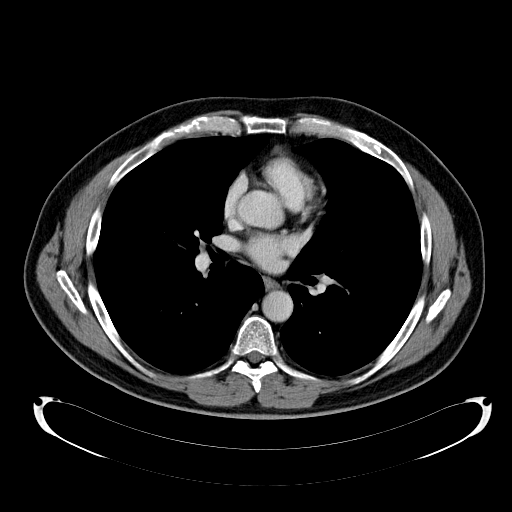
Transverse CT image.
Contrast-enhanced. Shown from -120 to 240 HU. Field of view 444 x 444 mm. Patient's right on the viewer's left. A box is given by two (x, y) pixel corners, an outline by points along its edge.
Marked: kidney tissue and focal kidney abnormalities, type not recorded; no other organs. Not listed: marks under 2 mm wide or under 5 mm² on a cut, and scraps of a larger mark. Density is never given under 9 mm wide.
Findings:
The slice lies above the level of the kidneys, by roughly 15 cm; no kidney tissue is cut.